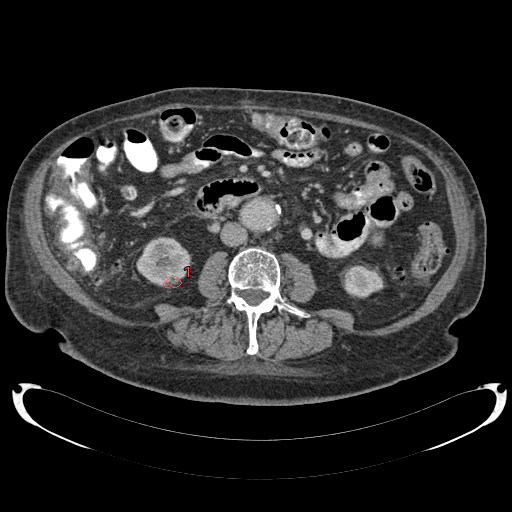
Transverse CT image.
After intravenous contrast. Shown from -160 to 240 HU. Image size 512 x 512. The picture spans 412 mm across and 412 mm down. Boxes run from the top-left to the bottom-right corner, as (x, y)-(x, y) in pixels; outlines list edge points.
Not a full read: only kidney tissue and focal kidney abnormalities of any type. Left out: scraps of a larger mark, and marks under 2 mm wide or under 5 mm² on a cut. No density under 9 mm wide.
Right kidney tissue: outline (158, 237) (170, 237) (171, 239) (174, 239) (177, 242) (179, 242) (190, 256) (190, 266) (186, 275) (180, 281) (173, 277) (170, 281) (168, 281) (165, 284) (165, 286) (160, 286) (157, 283) (148, 280) (139, 271) (137, 267) (137, 263) (139, 261) (139, 258) (143, 254) (145, 246) (149, 242) (157, 239), at the level of its lower pole. The left renal parenchyma is at (341, 264)-(386, 300), at the level of its lower pole.
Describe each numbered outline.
1. The right kidney has a focal abnormality of 12 x 7 mm, posterior part.